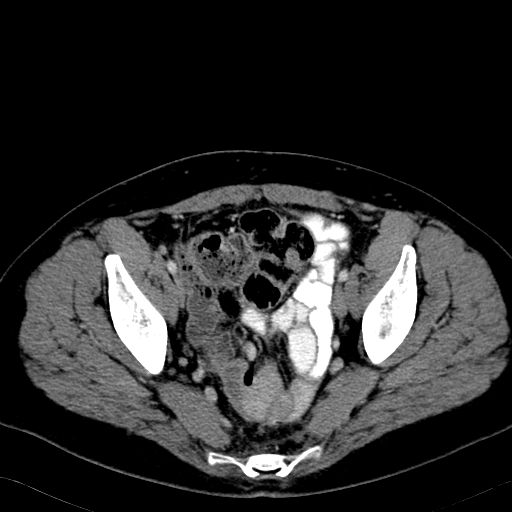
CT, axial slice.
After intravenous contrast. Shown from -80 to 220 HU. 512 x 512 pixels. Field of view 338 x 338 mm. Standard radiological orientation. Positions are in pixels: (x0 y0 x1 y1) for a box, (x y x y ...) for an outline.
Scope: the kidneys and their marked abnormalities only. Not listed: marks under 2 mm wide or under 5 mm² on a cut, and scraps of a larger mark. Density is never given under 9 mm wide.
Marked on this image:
The slice lies below the level of the kidneys, by about 12 cm; no kidney tissue is cut.